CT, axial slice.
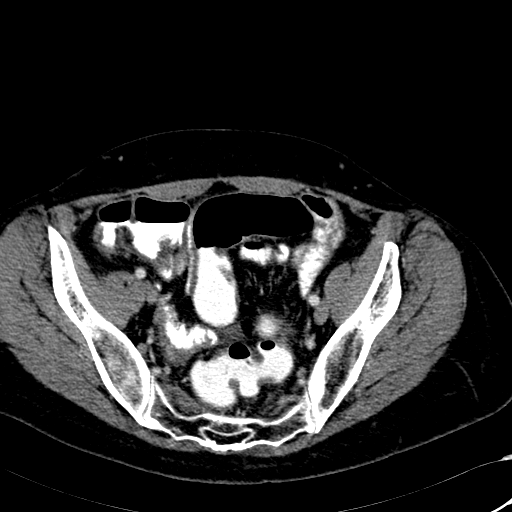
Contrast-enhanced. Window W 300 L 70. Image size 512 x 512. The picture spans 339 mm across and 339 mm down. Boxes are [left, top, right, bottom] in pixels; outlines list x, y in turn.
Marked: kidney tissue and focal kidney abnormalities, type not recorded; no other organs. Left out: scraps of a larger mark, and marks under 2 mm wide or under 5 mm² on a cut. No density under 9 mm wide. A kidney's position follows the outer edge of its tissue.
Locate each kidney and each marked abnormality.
No kidney is on this slice, which lies roughly 11 cm below the level of the kidney.